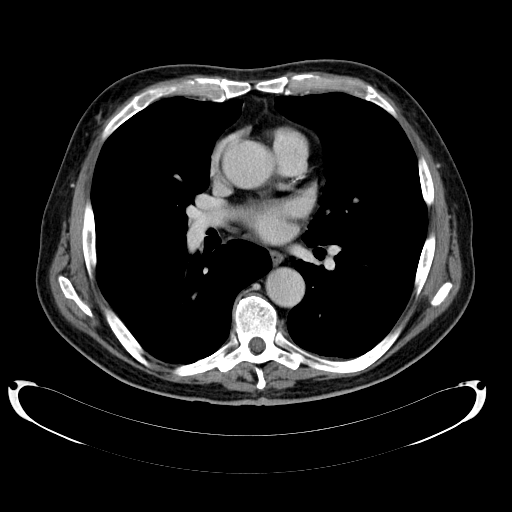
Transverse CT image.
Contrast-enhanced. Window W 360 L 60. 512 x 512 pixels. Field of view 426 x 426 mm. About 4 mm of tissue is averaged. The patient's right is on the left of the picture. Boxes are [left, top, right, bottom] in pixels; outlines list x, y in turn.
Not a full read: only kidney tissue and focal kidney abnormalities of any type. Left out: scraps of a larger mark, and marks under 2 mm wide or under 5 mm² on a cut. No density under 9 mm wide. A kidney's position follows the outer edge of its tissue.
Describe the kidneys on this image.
This slice is roughly 12 cm above the level of the kidneys and shows no kidney.